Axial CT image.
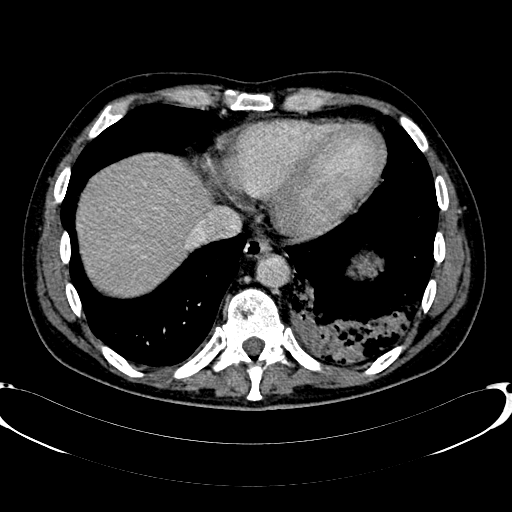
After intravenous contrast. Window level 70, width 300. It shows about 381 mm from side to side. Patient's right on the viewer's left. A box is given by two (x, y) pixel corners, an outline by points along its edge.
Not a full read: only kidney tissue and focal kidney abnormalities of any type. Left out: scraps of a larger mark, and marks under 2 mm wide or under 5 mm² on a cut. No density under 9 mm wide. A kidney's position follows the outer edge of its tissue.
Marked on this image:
No kidney is on this slice, which lies about 5 cm above the level of the kidneys.